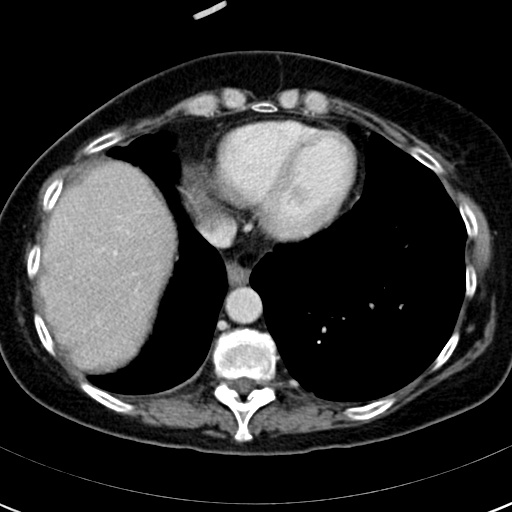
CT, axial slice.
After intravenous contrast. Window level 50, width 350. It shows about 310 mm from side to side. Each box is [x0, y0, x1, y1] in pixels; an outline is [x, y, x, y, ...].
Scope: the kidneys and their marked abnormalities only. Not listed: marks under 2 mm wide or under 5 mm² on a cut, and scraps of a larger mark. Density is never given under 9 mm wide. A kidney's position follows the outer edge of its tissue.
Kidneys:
No kidney is on this slice, which lies roughly 6 cm above the level of the kidneys.